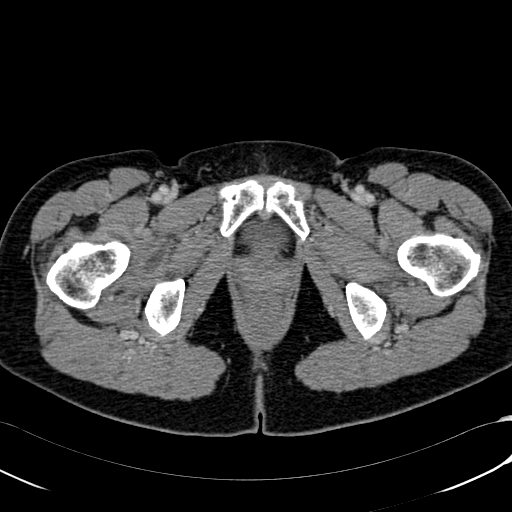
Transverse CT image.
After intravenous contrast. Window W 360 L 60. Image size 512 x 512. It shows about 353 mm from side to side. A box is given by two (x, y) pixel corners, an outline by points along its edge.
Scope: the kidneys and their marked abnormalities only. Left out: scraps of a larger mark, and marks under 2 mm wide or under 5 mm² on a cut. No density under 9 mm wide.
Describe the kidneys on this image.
The slice lies below the level of the kidneys, by roughly 20 cm; no kidney tissue is cut.